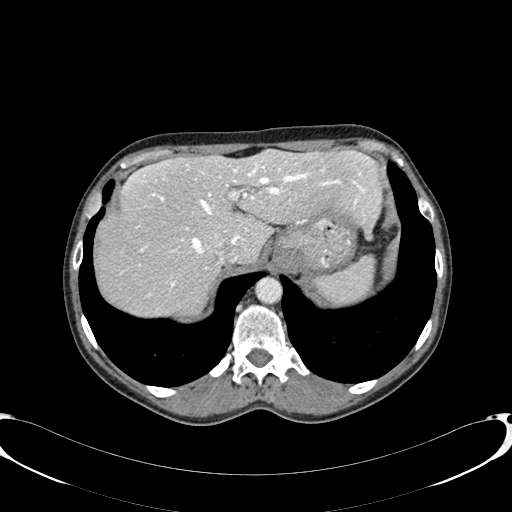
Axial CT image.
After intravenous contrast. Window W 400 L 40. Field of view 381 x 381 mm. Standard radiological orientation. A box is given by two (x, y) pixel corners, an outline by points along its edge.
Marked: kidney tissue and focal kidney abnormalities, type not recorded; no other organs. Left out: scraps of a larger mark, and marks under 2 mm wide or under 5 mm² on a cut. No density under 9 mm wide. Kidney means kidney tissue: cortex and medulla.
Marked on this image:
No kidney is on this slice, which lies less than 3 cm above the level of the kidneys.